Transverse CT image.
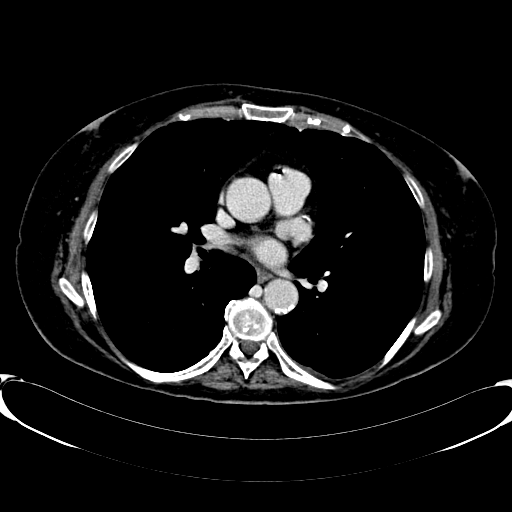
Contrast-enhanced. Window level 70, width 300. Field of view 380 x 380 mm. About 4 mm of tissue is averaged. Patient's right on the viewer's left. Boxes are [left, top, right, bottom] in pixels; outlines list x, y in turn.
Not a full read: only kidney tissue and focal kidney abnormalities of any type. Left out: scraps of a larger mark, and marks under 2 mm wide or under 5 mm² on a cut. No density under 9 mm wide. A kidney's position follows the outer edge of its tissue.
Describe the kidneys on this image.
The slice lies above the level of the kidney, by about 16 cm; no kidney tissue is cut.